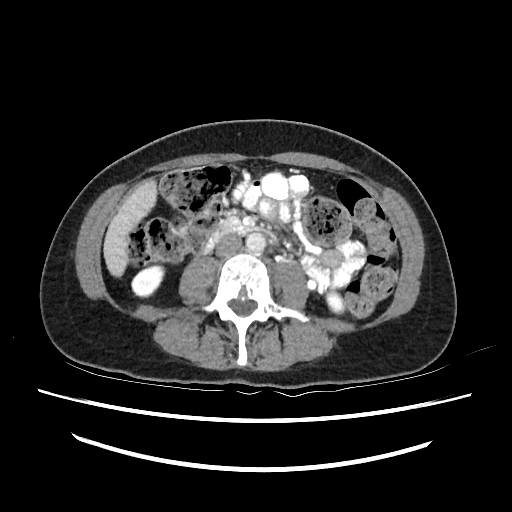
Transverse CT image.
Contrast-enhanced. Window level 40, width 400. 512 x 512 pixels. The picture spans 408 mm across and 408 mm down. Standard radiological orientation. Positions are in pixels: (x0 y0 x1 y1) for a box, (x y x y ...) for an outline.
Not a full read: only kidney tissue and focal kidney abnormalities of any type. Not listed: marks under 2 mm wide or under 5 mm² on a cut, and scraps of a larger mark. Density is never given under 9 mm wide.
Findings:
Right kidney tissue: (130 264 165 298), at the level of its lower pole. Left kidney (325 291 346 314), cut through its lower pole.
No focal abnormality is marked in either kidney on this image.